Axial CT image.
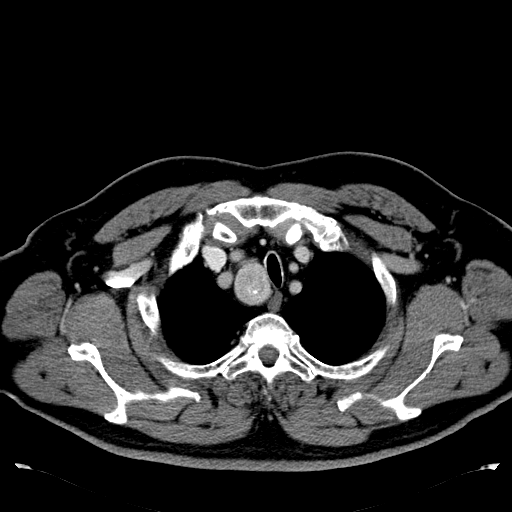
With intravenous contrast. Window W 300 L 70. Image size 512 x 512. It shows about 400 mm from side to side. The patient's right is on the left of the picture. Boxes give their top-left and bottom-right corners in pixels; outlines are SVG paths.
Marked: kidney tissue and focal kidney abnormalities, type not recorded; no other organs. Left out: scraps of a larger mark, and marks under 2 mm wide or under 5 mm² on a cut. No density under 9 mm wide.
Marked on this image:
This slice is roughly 24 cm above the level of the kidneys and shows no kidney.